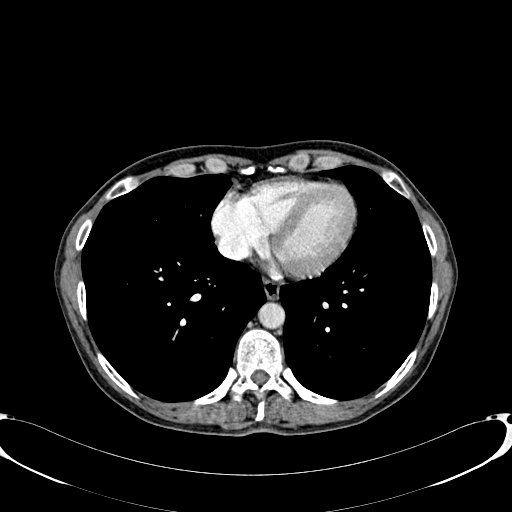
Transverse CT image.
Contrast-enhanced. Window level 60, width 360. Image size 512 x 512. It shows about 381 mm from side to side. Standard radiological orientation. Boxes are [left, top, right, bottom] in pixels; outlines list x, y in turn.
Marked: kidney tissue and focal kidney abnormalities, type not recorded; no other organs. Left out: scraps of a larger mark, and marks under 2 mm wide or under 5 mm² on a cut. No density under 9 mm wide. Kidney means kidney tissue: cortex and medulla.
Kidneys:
The slice lies above the level of the kidneys, by about 7 cm; no kidney tissue is cut.